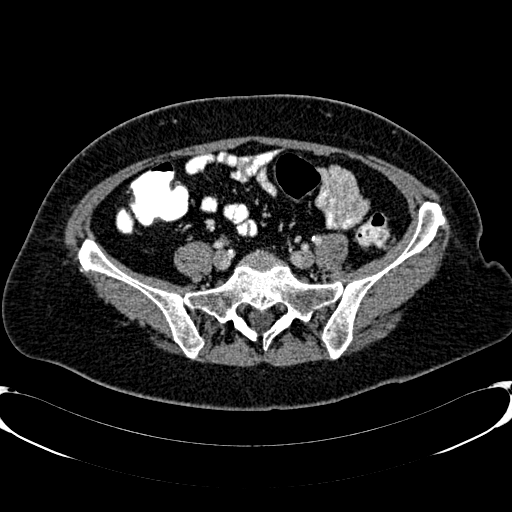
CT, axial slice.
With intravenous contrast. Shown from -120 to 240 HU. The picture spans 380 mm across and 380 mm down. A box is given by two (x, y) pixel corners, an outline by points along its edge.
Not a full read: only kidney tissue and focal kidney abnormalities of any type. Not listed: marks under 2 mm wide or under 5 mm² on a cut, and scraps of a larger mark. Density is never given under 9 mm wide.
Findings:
No kidney is on this slice, which lies roughly 4 cm below the level of the kidney.